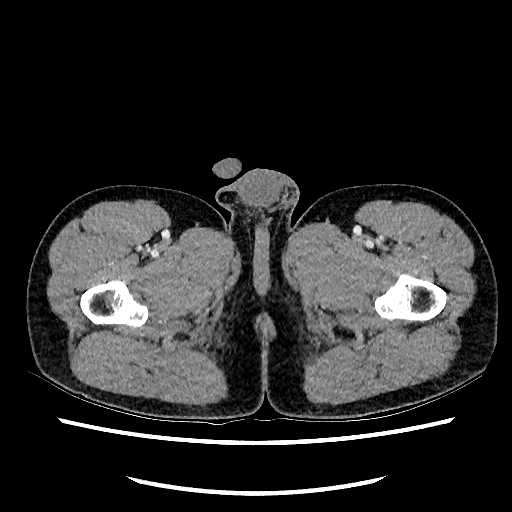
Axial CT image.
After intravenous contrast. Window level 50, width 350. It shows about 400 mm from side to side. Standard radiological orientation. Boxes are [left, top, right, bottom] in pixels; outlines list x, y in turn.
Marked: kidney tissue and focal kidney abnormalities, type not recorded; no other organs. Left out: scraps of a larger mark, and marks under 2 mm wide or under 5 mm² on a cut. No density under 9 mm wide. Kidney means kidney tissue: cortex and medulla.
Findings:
No kidney is on this slice, which lies about 25 cm below the level of the kidneys.